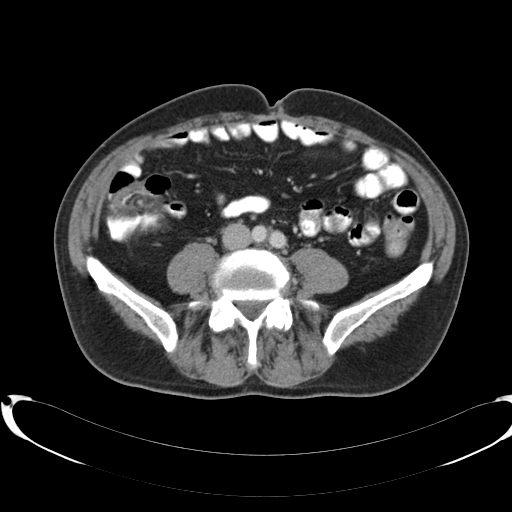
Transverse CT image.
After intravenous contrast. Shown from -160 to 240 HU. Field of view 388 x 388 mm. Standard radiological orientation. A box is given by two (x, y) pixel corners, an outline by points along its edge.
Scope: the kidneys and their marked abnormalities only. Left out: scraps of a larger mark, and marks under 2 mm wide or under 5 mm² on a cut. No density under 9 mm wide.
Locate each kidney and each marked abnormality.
The slice lies below the level of the kidneys, by less than 3 cm; no kidney tissue is cut.